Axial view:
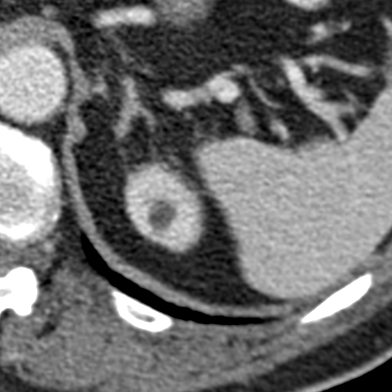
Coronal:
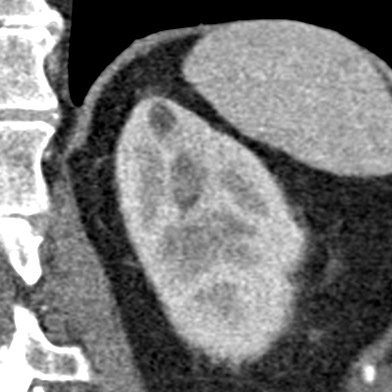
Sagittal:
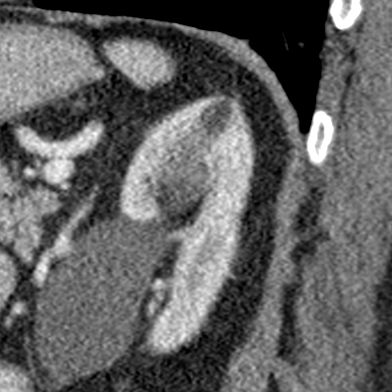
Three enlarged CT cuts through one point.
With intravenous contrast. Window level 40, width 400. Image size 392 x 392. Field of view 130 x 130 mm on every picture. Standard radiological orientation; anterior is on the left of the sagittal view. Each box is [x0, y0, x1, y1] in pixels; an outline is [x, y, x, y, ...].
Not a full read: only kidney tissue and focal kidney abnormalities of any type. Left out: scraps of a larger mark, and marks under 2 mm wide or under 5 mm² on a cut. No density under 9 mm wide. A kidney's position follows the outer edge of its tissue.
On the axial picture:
Left kidney tissue: outline [155, 164, 169, 169, 171, 173, 178, 176, 182, 182, 190, 188, 193, 195, 197, 197, 197, 203, 200, 207, 200, 232, 197, 240, 185, 246, 182, 250, 169, 249, 167, 246, 152, 241, 138, 232, 132, 221, 129, 208, 126, 206, 126, 186, 129, 184, 130, 177, 134, 171]; the slice crosses its upper pole.
Lesion of the left kidney, 12 mm, at [145, 195, 180, 233]; mean about -5 HU, hypodense to the adjacent parenchyma (130 HU).
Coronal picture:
Left kidney tissue: outline [149, 94, 159, 95, 162, 98, 161, 102, 155, 102, 150, 107, 147, 115, 154, 134, 166, 134, 178, 123, 176, 115, 166, 105, 167, 101, 178, 103, 185, 109, 196, 114, 202, 121, 232, 137, 254, 155, 274, 177, 299, 224, 302, 261, 295, 283, 295, 300, 292, 318, 287, 329, 273, 344, 265, 352, 253, 359, 227, 359, 215, 356, 197, 348, 185, 340, 166, 313, 136, 255, 133, 241, 123, 216, 116, 178, 116, 153, 125, 126, 130, 120, 136, 104, 144, 96].
Lesion of the left kidney, upper pole, 11 mm, at [145, 100, 180, 137].
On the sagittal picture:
Left kidney tissue: outline [209, 98, 214, 98, 215, 102, 202, 111, 195, 123, 207, 134, 218, 134, 226, 129, 235, 108, 239, 108, 242, 111, 250, 133, 253, 153, 251, 177, 241, 212, 232, 264, 204, 326, 193, 338, 176, 349, 164, 350, 152, 343, 152, 332, 157, 319, 164, 310, 188, 233, 198, 212, 199, 199, 191, 186, 184, 183, 175, 184, 160, 198, 159, 203, 161, 214, 159, 218, 151, 222, 136, 221, 129, 218, 122, 209, 122, 189, 133, 158, 137, 154, 141, 144, 147, 138, 149, 132, 159, 122, 179, 109, 196, 101].
The left kidney has a lesion of 14 mm, upper pole, at [192, 98, 237, 137].
The lesion at [145, 195, 180, 233] (axial), [145, 100, 180, 137] (coronal) and [192, 98, 237, 137] (sagittal) is one and the same: left kidney, upper pole, transverse 10 mm, AP 14 mm, craniocaudal 12 mm.